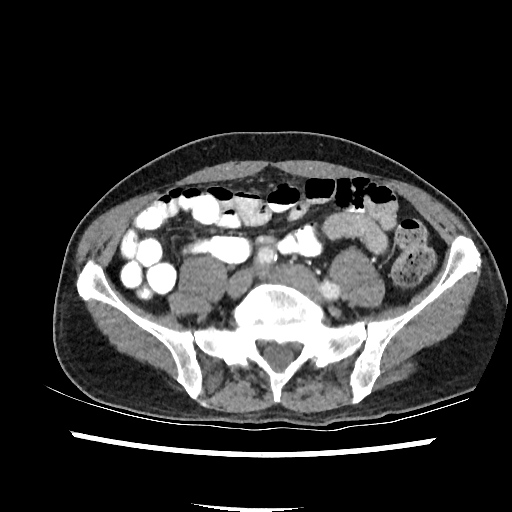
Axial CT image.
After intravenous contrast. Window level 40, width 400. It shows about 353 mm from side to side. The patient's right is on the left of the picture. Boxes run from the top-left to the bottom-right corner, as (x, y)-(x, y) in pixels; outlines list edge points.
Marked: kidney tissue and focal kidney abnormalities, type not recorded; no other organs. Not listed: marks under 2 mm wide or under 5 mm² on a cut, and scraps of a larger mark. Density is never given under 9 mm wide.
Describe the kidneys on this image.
No kidney is on this slice, which lies roughly 7 cm below the level of the kidneys.